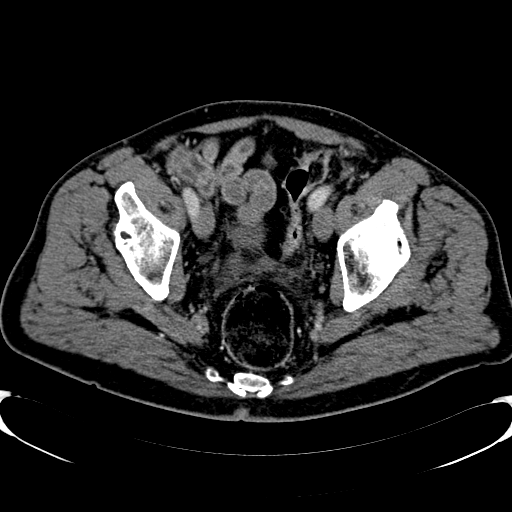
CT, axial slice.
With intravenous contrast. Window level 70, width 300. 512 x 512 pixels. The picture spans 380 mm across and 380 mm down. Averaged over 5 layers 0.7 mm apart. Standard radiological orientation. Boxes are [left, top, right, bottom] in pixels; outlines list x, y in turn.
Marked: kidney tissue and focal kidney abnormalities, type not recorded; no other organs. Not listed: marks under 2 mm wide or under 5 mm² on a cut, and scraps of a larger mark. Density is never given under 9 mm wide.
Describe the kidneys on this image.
This slice is about 13 cm below the level of the kidneys and shows no kidney.